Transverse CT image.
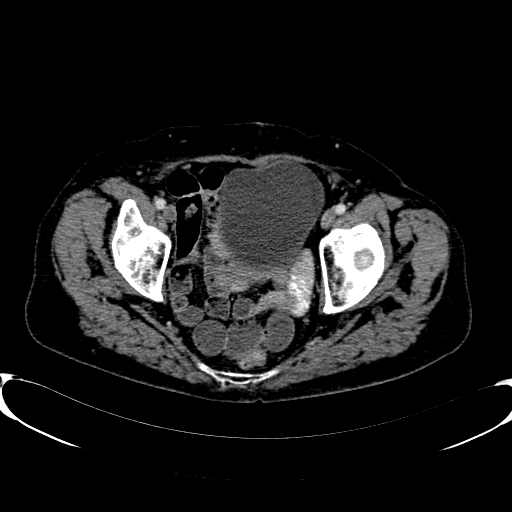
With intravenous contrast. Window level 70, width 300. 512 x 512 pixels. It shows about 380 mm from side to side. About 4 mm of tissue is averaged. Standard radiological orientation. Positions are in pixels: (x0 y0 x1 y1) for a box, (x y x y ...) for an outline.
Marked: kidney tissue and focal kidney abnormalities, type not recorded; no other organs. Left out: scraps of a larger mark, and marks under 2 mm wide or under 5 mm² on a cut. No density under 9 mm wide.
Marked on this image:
This slice is roughly 10 cm below the level of the kidney and shows no kidney.